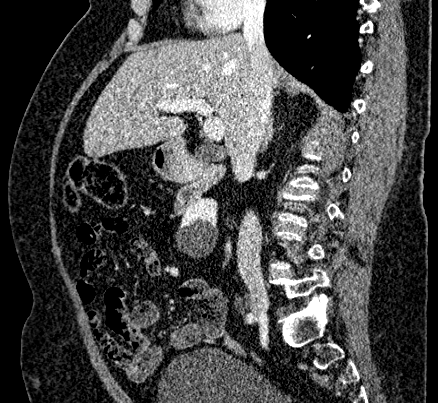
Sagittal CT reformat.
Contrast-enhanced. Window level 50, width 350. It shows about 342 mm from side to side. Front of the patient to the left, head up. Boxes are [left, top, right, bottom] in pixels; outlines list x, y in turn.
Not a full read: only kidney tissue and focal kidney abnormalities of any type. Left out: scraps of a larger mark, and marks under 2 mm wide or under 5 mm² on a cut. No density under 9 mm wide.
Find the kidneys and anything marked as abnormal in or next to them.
Right kidney tissue: outline [201, 200, 211, 200, 216, 204, 218, 209, 217, 215, 218, 232, 215, 233, 211, 226, 202, 221, 197, 221, 184, 228, 181, 231, 178, 231, 178, 228, 184, 217, 184, 212, 188, 208].
The right kidney has a focal abnormality of 3.1 x 2.9 cm, at [175, 219, 217, 258]; average density 15 HU, lower than the kidney tissue beside it (about 165 HU).